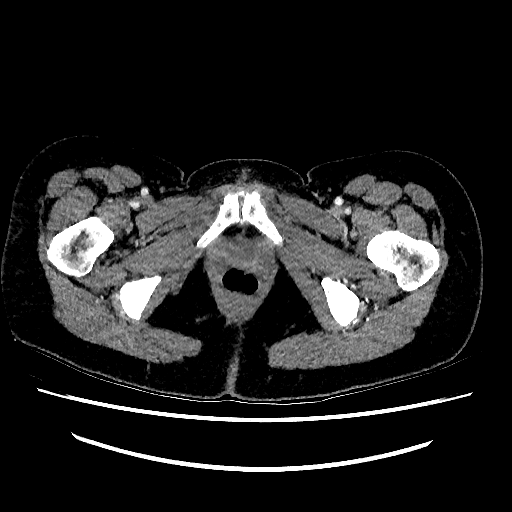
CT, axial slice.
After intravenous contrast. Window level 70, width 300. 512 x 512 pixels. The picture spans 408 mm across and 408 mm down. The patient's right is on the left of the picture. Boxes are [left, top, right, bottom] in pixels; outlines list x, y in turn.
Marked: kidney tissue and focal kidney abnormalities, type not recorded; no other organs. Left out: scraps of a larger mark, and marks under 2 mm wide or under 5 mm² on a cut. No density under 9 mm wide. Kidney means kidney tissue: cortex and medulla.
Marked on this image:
The slice lies below the level of the kidneys, by roughly 23 cm; no kidney tissue is cut.